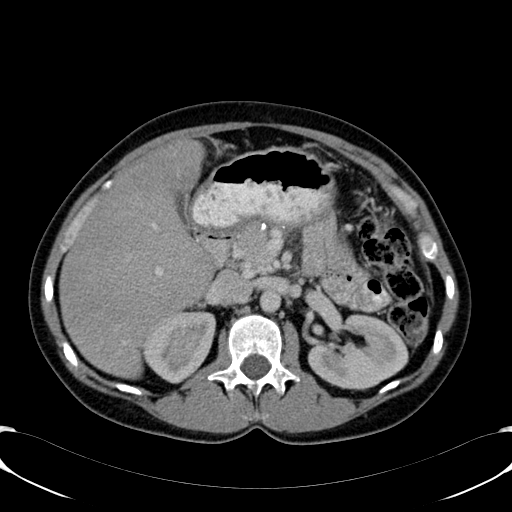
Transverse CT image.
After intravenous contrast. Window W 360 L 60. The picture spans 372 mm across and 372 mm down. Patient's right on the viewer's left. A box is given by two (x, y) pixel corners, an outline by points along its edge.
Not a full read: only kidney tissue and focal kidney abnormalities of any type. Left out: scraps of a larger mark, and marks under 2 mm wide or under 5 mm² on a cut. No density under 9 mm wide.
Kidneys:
The right renal parenchyma is at (142, 311)-(218, 385), cut through its upper third. Left kidney tissue: (306, 312)-(410, 391), cut through its middle third.
No focal abnormality is marked in either kidney on this image.